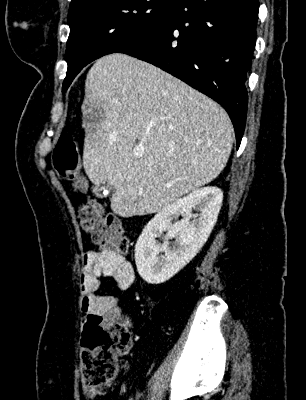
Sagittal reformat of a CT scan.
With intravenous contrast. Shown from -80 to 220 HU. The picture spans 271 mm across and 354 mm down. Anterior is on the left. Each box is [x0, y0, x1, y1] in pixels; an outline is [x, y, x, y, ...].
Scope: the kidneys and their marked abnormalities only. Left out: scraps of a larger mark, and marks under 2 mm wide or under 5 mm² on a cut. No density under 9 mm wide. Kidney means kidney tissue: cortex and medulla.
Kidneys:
The right renal parenchyma is at [133, 184, 225, 286].
No focal abnormality is marked in the right kidney on this image.